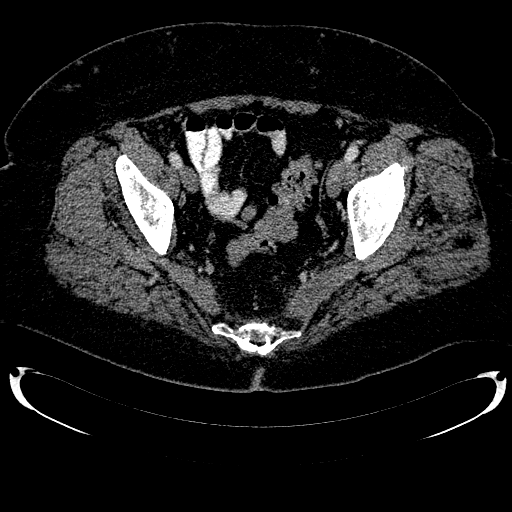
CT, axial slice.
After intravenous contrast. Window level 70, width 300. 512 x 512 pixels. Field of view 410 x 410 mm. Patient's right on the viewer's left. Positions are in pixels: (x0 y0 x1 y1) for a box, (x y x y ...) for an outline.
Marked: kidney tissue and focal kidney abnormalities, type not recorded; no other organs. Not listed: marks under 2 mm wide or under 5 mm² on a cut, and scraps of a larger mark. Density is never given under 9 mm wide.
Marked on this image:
No kidney is on this slice, which lies roughly 12 cm below the level of the kidney.